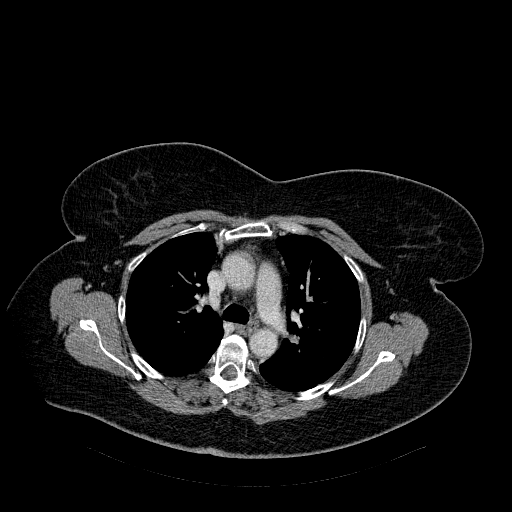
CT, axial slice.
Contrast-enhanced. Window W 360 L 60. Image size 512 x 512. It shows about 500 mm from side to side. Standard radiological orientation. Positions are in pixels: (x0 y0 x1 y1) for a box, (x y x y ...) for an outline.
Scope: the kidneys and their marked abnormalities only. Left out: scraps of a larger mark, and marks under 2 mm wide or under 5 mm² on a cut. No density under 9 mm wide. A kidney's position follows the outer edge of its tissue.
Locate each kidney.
The slice lies above the level of the kidneys, by roughly 17 cm; no kidney tissue is cut.
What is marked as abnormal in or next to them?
None.